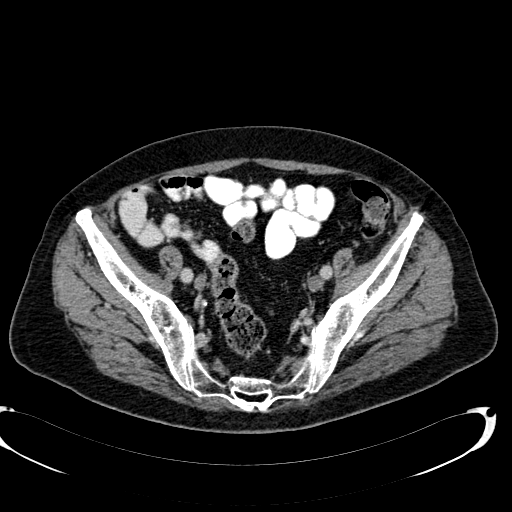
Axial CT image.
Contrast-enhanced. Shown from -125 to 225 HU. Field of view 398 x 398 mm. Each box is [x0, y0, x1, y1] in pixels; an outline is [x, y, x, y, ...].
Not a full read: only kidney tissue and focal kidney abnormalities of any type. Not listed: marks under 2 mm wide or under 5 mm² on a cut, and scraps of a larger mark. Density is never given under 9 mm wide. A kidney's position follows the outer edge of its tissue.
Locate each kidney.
This slice is roughly 12 cm below the level of the kidneys and shows no kidney.
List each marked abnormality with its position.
None.